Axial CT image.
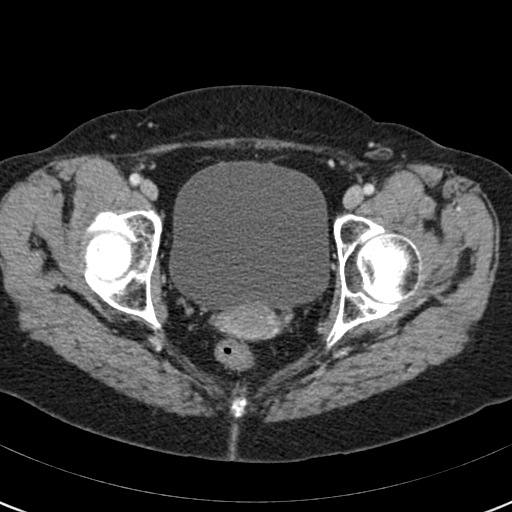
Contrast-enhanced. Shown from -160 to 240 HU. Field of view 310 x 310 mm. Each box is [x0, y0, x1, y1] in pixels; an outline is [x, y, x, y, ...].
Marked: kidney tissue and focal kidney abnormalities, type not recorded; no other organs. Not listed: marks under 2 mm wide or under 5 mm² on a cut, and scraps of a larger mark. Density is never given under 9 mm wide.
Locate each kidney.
This slice is about 19 cm below the level of the kidneys and shows no kidney.
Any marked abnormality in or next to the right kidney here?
No.
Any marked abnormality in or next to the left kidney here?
No.